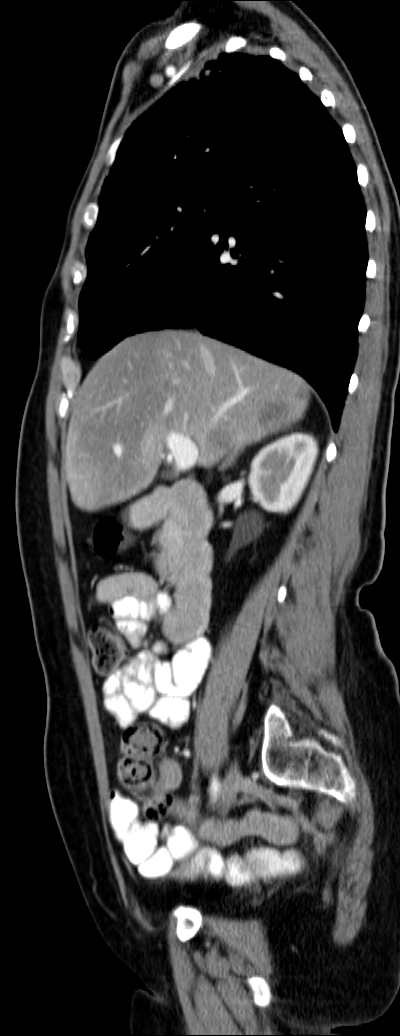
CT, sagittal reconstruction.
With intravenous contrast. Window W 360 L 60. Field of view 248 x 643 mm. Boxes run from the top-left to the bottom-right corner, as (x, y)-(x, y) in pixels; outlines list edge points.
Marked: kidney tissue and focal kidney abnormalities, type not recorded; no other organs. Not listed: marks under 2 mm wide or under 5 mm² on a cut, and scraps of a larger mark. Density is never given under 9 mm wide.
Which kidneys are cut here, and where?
Right kidney tissue: (247, 431)-(320, 515).
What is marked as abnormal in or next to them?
No focal lesion is recorded in the right kidney on this cut.